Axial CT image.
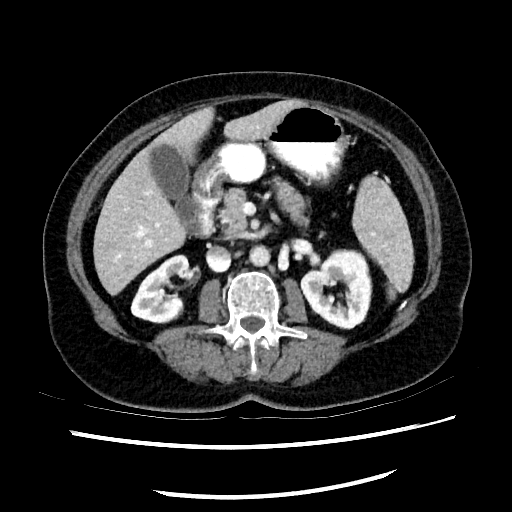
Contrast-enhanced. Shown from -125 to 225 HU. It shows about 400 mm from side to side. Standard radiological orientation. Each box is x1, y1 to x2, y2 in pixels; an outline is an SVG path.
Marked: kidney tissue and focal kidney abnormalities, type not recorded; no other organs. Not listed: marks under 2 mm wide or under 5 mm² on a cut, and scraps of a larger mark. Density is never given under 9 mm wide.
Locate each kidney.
The right renal parenchyma is at x1=129 y1=253 x2=191 y2=325. Left kidney x1=299 y1=249 x2=373 y2=330.
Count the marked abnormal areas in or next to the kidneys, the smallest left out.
None.
No focal abnormality is recorded in either kidney on this cut.